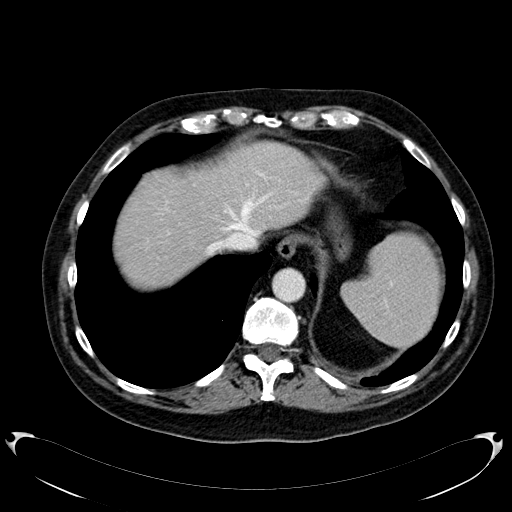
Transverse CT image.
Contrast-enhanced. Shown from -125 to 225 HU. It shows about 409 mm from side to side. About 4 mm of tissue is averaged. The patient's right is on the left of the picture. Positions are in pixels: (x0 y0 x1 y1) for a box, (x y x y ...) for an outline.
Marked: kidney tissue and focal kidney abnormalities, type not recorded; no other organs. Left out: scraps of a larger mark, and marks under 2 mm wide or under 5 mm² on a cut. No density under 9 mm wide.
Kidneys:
No kidney is on this slice, which lies less than 3 cm above the level of the kidneys.